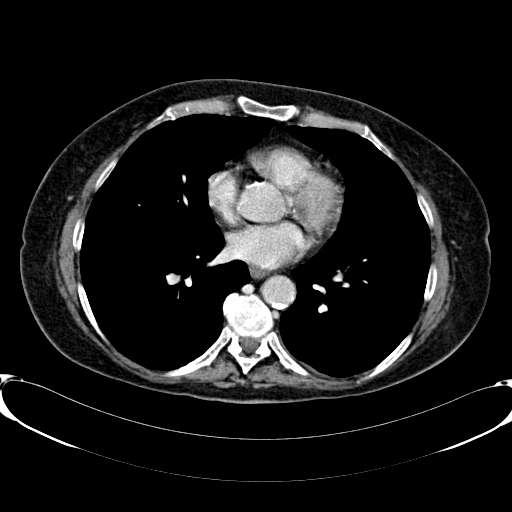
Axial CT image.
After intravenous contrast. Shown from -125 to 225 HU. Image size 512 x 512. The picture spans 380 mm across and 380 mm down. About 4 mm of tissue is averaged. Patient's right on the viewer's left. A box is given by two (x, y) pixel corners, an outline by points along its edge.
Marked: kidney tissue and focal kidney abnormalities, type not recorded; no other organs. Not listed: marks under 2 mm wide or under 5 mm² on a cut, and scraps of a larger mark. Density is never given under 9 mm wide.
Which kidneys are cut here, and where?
No kidney is on this slice, which lies about 14 cm above the level of the kidney.
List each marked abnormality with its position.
None.